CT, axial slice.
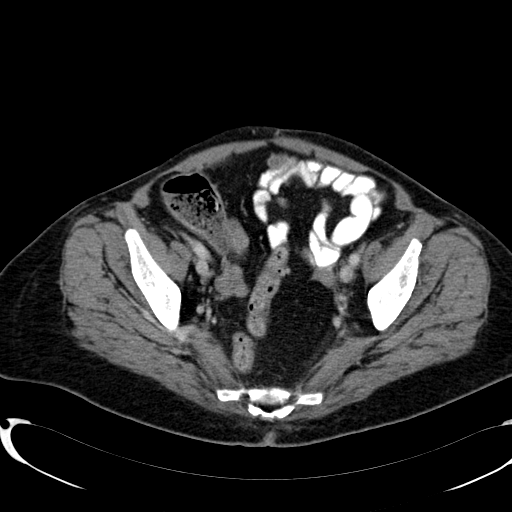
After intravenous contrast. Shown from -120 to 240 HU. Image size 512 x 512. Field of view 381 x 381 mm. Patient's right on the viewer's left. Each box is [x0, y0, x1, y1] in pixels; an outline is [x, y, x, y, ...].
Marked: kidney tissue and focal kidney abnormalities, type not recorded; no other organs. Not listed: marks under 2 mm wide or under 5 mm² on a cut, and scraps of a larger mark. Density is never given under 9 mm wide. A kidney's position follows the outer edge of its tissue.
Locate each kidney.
No kidney is on this slice, which lies about 10 cm below the level of the kidneys.
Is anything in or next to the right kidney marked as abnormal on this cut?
No.
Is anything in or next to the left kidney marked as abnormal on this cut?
No.